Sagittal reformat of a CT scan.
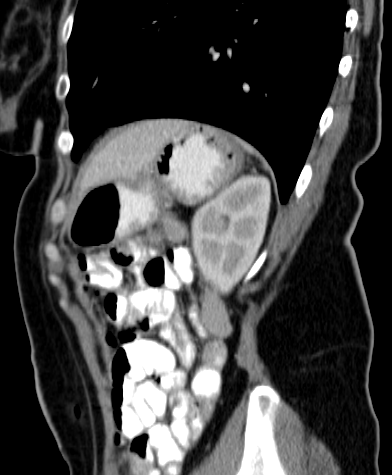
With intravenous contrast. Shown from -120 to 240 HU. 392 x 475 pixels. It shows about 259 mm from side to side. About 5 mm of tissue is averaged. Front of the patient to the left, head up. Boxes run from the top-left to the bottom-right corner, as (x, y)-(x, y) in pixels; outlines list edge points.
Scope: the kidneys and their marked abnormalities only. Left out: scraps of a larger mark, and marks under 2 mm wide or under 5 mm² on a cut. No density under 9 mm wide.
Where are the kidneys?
Left kidney tissue: outline (249, 175) (262, 176) (270, 183) (270, 207) (267, 215) (266, 232) (262, 245) (248, 271) (231, 290) (230, 293) (228, 295) (223, 295) (210, 282) (204, 279) (195, 260) (193, 249) (193, 214) (224, 191) (235, 181).
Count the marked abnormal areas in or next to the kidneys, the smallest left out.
None.
No focal abnormality is marked in the left kidney on this image.